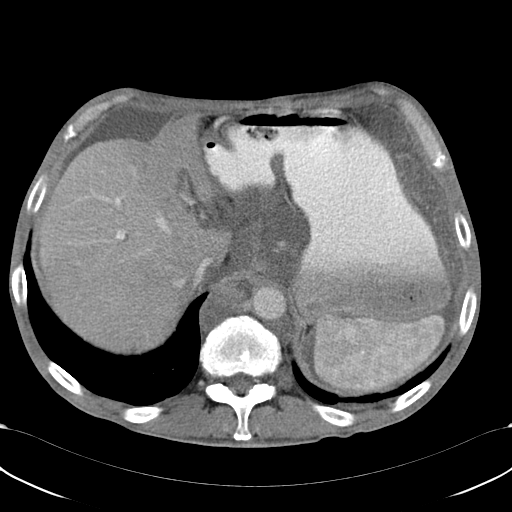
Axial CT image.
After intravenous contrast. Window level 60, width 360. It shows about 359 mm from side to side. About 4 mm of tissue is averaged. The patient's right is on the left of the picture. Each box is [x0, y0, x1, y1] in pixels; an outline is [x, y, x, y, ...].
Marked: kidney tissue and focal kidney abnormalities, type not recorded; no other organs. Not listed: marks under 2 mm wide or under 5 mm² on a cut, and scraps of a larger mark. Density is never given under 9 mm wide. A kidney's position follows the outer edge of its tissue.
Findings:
No kidney is on this slice, which lies about 4 cm above the level of the kidney.